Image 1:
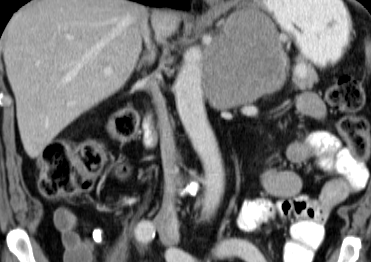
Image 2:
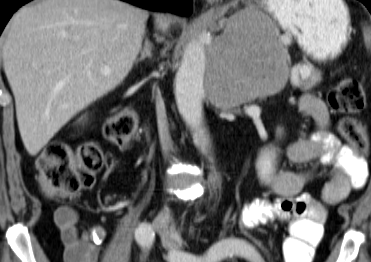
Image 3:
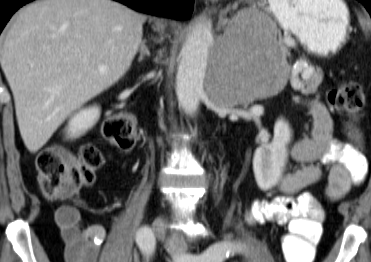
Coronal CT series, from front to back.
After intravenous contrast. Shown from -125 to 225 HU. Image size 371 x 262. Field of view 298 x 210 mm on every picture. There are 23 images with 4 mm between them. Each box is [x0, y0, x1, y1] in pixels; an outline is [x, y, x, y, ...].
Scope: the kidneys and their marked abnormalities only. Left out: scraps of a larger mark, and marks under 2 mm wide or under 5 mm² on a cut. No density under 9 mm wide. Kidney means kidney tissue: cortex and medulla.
The left kidney comes into view on image 2. The right kidney comes into view on image 3. On image 2, left kidney [254, 147, 281, 185]. No abnormality is marked on images 1 to 3.
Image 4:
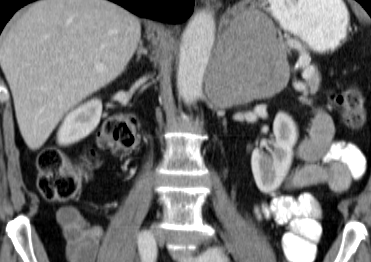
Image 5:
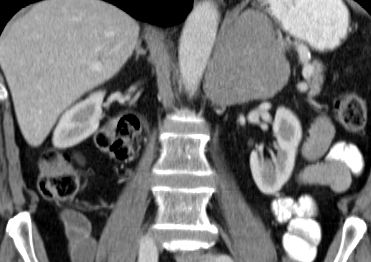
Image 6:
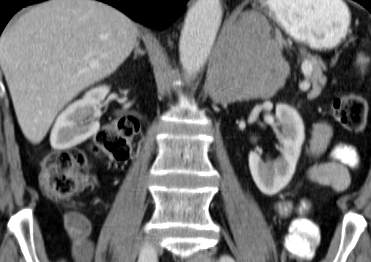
Image 4: right kidney [54, 96, 105, 148] and left kidney [249, 110, 300, 194]. No abnormality is marked on images 4 to 6.
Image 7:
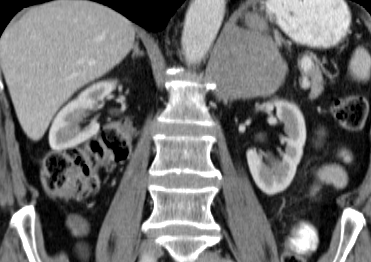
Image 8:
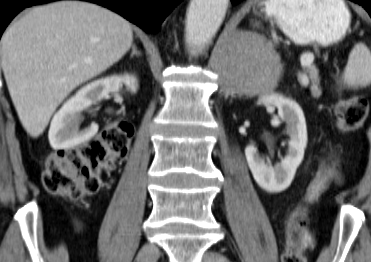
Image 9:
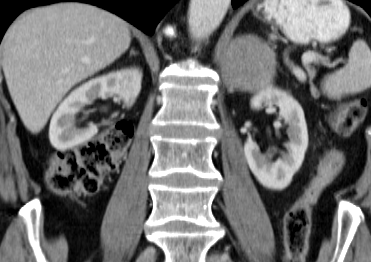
On image 8, right kidney [46, 72, 139, 151] and left kidney [243, 91, 310, 195]. No abnormality is marked on images 7 to 9.
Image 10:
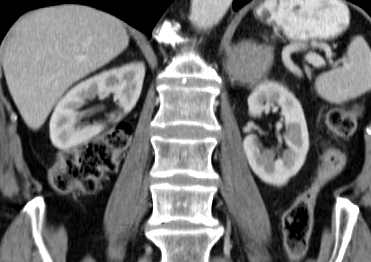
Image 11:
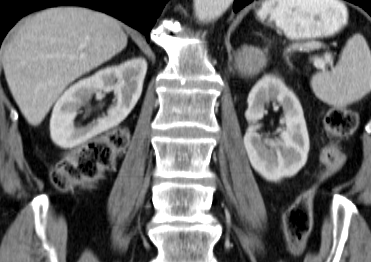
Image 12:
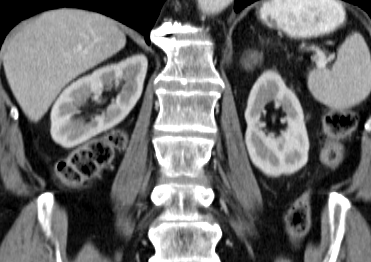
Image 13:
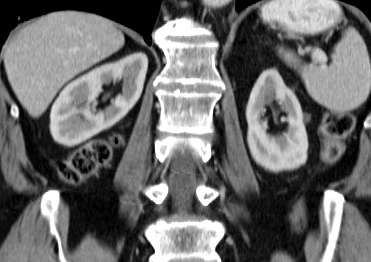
On image 10, right kidney [48, 61, 147, 152] and left kidney [242, 78, 311, 188]. No abnormality is marked on images 10 to 13.
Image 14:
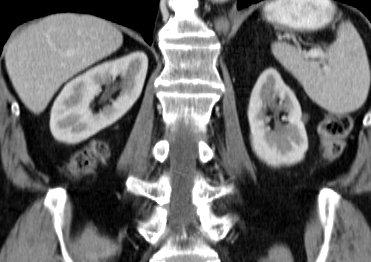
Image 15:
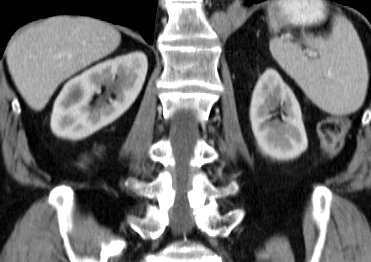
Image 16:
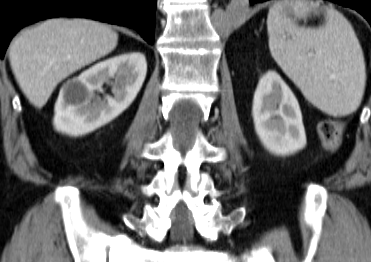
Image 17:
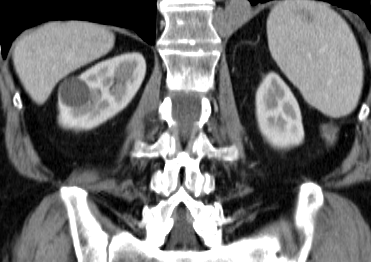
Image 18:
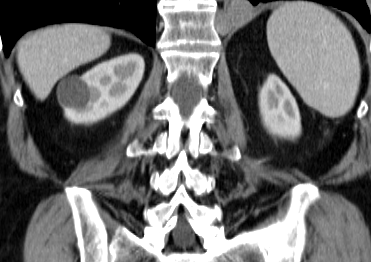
On image 14, right kidney [48, 48, 150, 146] and left kidney [245, 65, 310, 168]. The right kidney shows an abnormality that goes on past image 18.
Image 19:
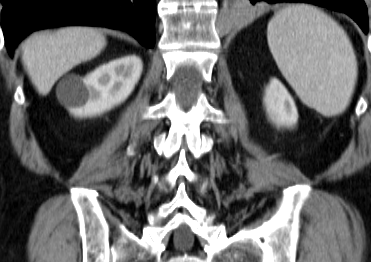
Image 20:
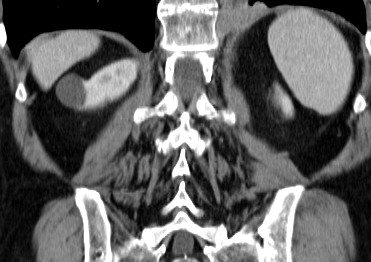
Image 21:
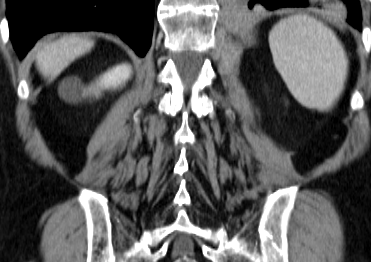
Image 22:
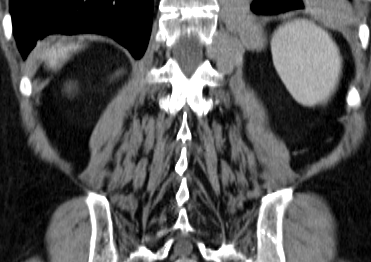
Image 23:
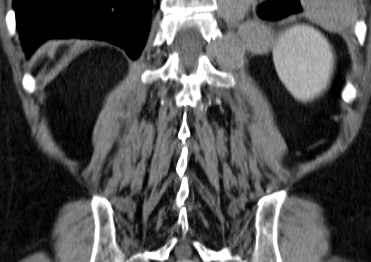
On image 20, right kidney outline [122, 60, 134, 60, 138, 65, 138, 74, 129, 89, 102, 108, 79, 109, 86, 97, 82, 80, 88, 81, 92, 75, 97, 71, 112, 63] and left kidney [272, 85, 296, 118]. Abnormality of the right kidney, 2.8 x 2.6 cm, on images 15 to 21, widest on image 18 at [57, 74, 92, 111]; about 10 HU inside, close to water in density. The left kidney ends on image 20. Right kidney: last seen on image 21.
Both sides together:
The right kidney has about 150 mL of tissue and one marked abnormality.
Left kidney: about 11 cm long, about 130 mL of kidney tissue, no marked abnormalities.